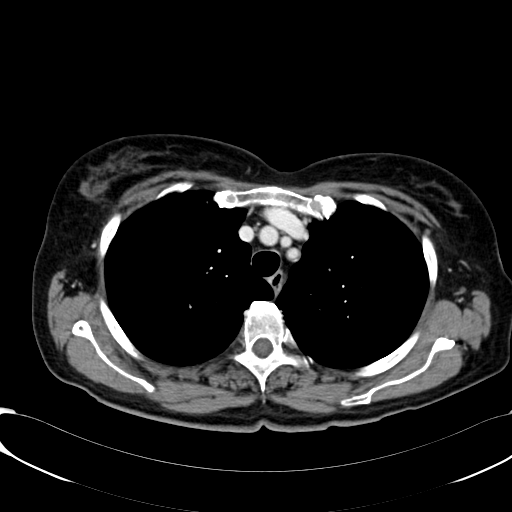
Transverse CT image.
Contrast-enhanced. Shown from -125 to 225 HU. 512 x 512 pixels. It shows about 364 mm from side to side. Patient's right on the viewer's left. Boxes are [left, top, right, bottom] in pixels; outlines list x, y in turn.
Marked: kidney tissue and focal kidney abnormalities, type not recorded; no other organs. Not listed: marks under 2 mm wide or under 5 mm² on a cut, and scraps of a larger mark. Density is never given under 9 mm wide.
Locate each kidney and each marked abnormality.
The slice lies above the level of the kidneys, by about 22 cm; no kidney tissue is cut.